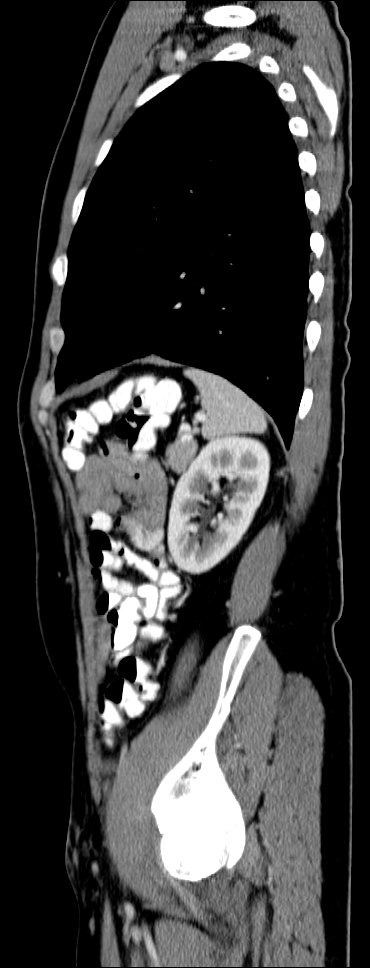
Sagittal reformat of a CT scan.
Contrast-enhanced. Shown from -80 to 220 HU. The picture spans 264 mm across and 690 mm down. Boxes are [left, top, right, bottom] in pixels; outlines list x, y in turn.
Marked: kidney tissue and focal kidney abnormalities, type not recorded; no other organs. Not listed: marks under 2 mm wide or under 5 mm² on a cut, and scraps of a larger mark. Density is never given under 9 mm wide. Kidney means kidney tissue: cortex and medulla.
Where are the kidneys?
The left renal parenchyma is at [165, 434, 272, 576].
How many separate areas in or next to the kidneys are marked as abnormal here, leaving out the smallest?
None.
No focal abnormality is marked in the left kidney on this image.